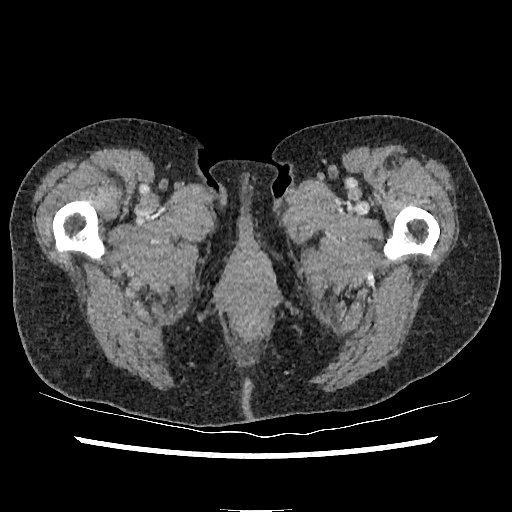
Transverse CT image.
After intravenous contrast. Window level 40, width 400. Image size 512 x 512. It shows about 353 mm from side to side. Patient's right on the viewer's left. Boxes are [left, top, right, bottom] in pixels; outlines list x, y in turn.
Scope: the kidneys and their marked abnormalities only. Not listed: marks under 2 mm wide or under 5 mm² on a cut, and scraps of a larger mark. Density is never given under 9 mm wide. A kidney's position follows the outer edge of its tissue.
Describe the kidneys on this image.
The slice lies below the level of the kidneys, by roughly 21 cm; no kidney tissue is cut.